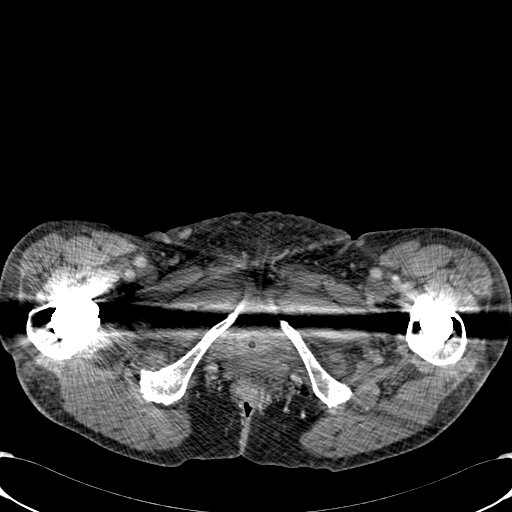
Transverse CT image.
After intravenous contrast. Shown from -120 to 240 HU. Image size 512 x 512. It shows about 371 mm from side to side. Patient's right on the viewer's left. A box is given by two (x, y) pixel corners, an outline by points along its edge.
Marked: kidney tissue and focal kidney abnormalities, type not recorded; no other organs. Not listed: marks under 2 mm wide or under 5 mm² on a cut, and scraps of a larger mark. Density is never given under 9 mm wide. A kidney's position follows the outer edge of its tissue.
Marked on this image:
No kidney is on this slice, which lies about 20 cm below the level of the kidneys.